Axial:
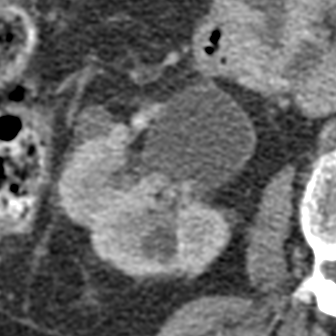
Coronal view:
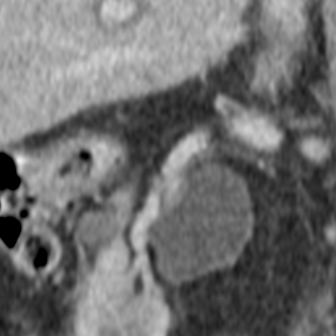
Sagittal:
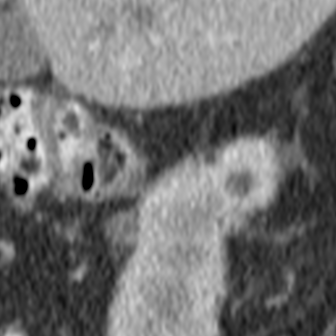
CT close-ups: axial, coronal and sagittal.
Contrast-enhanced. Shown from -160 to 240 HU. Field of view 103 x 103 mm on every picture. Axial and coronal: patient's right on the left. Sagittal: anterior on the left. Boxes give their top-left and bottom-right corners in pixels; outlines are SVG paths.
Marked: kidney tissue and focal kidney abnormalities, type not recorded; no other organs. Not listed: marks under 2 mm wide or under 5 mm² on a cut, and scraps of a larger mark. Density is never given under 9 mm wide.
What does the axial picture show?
Right kidney tissue: outline M121 123L129 129V141L122 151L119 171L129 179L132 186L140 189L162 209H173L180 202H197L216 210L226 218V243L216 258L203 269L197 272H190L186 275L174 272L163 278H153L142 272H125L120 270L96 254L93 246V233L78 220L69 216L63 197L59 208V178L72 152L86 141L107 138L111 134V129Z; the slice crosses its interpolar region.
The right kidney has a focal abnormality of 1.5 x 1.2 cm, anterior part, at x1=70 y1=103 x2=121 y2=148; mean about 30 HU, lower than the kidney tissue beside it (about 100 HU).
Focal abnormality of the right kidney, posteromedial part, 1.4 x 1.2 cm, at x1=138 y1=223 x2=181 y2=266; about 0 HU inside, close to water in density.
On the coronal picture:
Right kidney tissue: x1=68 y1=233 x2=175 y2=335 (partly outside the picture).
- Focal abnormality of the right kidney, 1.7 x 1.3 cm, at x1=70 y1=205 x2=120 y2=253.
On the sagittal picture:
Right kidney tissue: outline M239 139L264 140L268 150L274 155L271 161L275 169V181L271 191L253 217L249 221L234 223L228 233L226 239L224 289L218 297L215 310L214 335H110L112 304L119 289L127 258L139 237L140 229L137 224L146 195L153 185L165 175L195 158H208Z (partly outside the picture).
- 1.5 x 1.2 cm focal abnormality of the right kidney, anterior part, at x1=103 y1=205 x2=142 y2=253.
- The right kidney has a focal abnormality of 1.0 x 0.9 cm, posterior part, at x1=223 y1=166 x2=259 y2=199.
- 1.7 x 1.1 cm focal abnormality of the right kidney, posterior part, at x1=263 y1=137 x2=315 y2=175.
Axial x1=70 y1=103 x2=121 y2=148, coronal x1=70 y1=205 x2=120 y2=253 and sagittal x1=103 y1=205 x2=142 y2=253 show the same focal abnormality: right kidney, anterior part, at the junction of the lower pole and interpolar region, 14 x 13 x 14 mm (transverse x AP x craniocaudal).